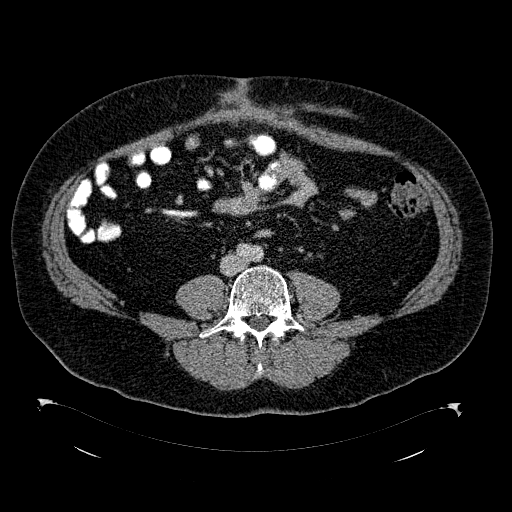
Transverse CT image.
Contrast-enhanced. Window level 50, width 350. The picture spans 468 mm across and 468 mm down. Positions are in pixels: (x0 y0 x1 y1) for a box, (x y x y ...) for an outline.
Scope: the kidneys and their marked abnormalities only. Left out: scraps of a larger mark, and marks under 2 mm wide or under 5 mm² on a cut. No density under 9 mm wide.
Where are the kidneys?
No kidney is on this slice, which lies roughly 3 cm below the level of the kidneys.
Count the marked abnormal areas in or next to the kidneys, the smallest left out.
None.